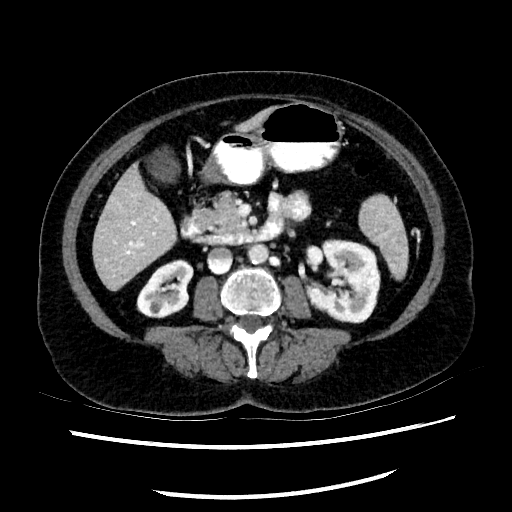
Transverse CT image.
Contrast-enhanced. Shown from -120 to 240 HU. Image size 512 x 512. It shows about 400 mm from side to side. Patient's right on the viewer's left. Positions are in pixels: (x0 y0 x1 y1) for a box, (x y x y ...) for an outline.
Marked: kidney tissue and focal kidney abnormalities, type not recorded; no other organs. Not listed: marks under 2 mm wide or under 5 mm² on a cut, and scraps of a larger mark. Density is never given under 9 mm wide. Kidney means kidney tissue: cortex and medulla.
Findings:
Right kidney tissue: (135 258 196 319); the slice crosses its lower pole. Left kidney (308 238 382 324), cut through its interpolar region.
- Lesion of the right kidney, posterolateral part, 10 by 9 mm, at (149 301 162 315); mean about 35 HU, hypodense to the adjacent parenchyma (165 HU).
No focal abnormality is marked in the left kidney on this image.